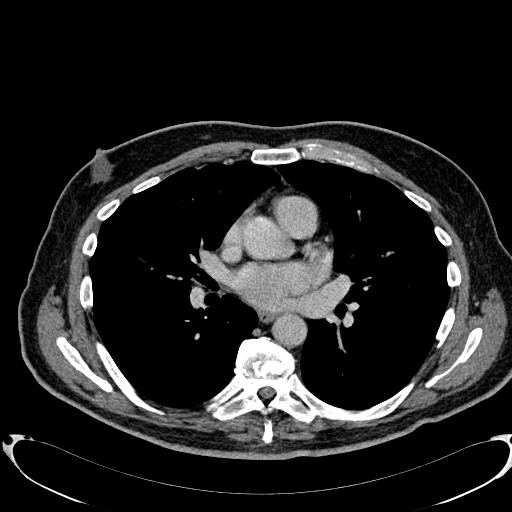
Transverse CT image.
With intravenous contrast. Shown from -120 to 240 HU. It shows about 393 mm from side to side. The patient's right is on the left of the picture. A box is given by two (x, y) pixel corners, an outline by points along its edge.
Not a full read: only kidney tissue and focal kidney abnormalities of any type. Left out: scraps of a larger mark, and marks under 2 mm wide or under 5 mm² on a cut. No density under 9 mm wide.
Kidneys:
This slice is roughly 15 cm above the level of the kidneys and shows no kidney.